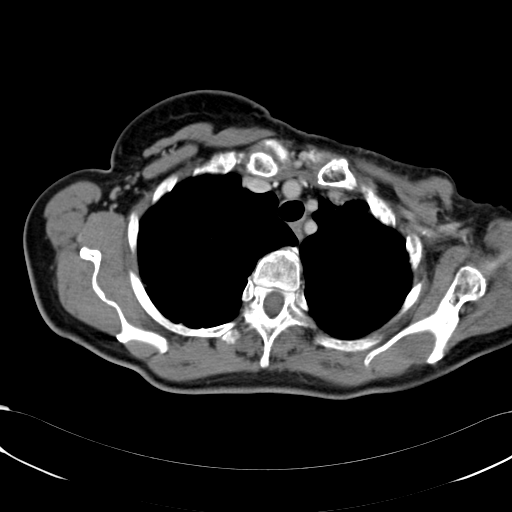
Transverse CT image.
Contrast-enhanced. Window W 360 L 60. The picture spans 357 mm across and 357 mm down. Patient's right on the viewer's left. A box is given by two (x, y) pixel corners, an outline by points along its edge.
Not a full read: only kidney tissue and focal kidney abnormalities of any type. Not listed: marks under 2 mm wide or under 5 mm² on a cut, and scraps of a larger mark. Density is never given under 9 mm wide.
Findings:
This slice is roughly 24 cm above the level of the kidneys and shows no kidney.